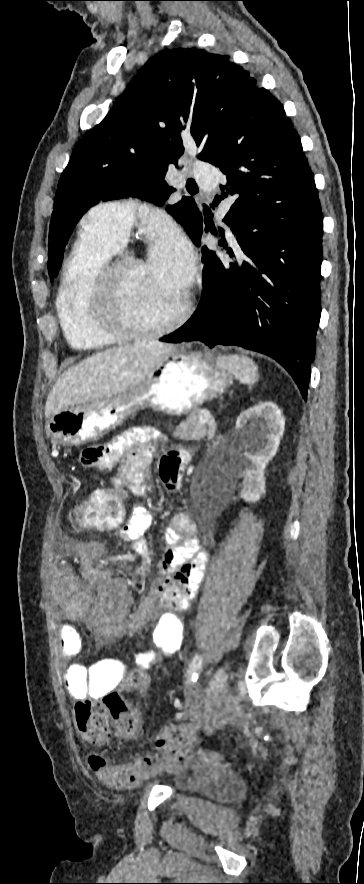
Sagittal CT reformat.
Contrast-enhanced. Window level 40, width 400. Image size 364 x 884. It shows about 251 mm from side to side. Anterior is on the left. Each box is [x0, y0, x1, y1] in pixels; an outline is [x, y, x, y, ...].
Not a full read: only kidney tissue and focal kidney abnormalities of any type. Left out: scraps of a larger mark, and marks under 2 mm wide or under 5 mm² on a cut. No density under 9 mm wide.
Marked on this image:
Left kidney [234, 399, 287, 501].
No abnormality is recorded in the left kidney on this cut.